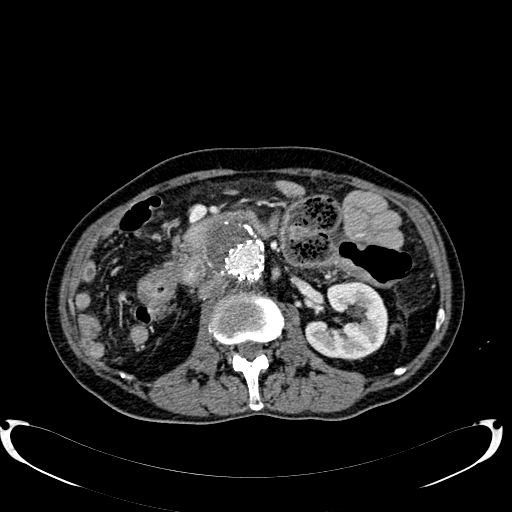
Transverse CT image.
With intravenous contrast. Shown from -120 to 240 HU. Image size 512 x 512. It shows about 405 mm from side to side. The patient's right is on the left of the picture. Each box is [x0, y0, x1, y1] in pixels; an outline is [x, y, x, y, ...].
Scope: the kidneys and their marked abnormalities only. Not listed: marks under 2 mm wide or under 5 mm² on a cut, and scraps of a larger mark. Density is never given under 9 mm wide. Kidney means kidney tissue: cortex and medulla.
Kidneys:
The right renal fossa holds no kidney. Left kidney tissue: outline [356, 282, 364, 283, 372, 287, 382, 298, 383, 304, 386, 307, 387, 311, 386, 338, 384, 339, 381, 348, 364, 358, 343, 359, 326, 357, 325, 355, 319, 353, 318, 351, 312, 348, 311, 345, 308, 343, 306, 338, 306, 326, 308, 322, 321, 321, 325, 322, 331, 329, 339, 331, 341, 334, 342, 334, 344, 326, 346, 324, 359, 324, 362, 321, 362, 318, 368, 310, 365, 307, 356, 304, 350, 305, 342, 311, 337, 311, 330, 304, 329, 298, 327, 297, 327, 291, 330, 287, 337, 286, 338, 284], at the level of its interpolar region.
| Finding and side | Description | Size on this cut | Attenuation | Position |
|---|---|---|---|---|
| lesion, left kidney | anterior part | 16 by 11 mm | about 15 HU inside, darker than the nearby kidney tissue (about 135 HU) | [346, 303, 369, 319] |